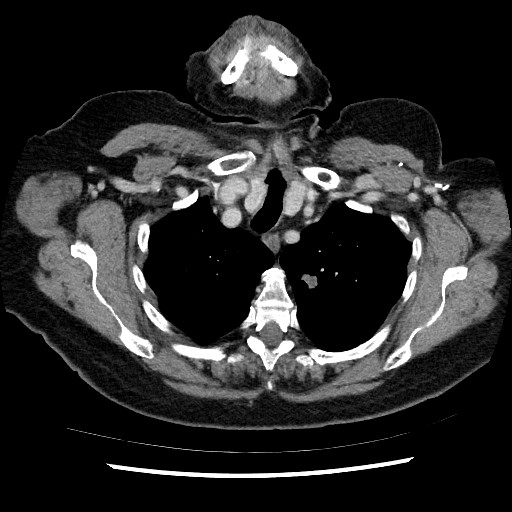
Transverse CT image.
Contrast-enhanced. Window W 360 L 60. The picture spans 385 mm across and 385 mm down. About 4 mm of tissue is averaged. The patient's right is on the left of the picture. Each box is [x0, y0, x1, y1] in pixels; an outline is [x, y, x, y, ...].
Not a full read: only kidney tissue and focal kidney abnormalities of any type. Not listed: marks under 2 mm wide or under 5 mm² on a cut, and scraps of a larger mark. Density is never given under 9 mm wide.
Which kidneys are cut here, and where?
This slice is about 17 cm above the level of the kidneys and shows no kidney.
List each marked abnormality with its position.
None.